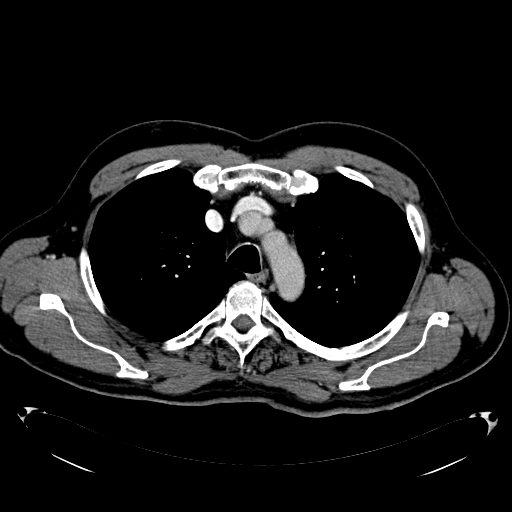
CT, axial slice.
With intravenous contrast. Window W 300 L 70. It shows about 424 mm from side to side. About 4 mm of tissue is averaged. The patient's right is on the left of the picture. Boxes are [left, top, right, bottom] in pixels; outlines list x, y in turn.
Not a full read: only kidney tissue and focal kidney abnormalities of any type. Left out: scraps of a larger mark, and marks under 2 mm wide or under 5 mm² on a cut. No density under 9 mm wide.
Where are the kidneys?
The slice lies above the level of the kidney, by about 21 cm; no kidney tissue is cut.
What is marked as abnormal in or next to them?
None.